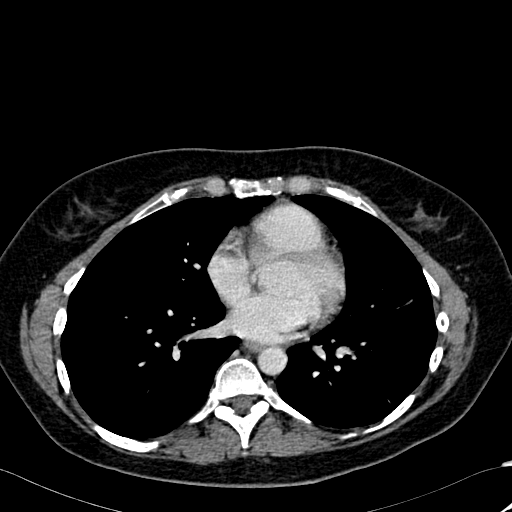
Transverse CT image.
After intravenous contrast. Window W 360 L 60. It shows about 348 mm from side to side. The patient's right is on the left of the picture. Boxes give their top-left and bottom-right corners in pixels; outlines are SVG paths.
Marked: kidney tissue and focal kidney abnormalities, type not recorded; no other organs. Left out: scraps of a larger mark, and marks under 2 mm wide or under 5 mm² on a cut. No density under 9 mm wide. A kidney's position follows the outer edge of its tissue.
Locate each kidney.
The slice lies above the level of the kidneys, by about 10 cm; no kidney tissue is cut.
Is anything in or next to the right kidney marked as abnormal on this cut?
No.
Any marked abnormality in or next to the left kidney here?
No.